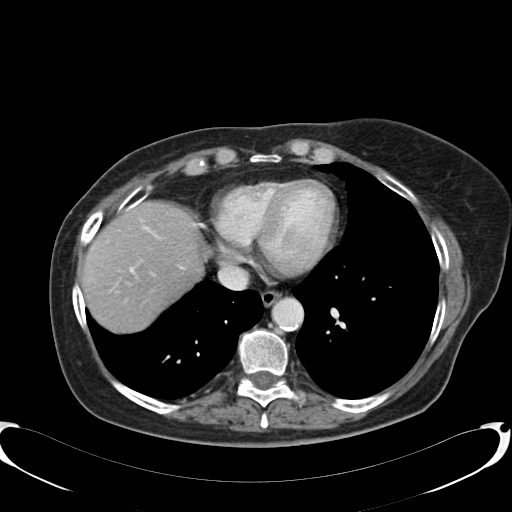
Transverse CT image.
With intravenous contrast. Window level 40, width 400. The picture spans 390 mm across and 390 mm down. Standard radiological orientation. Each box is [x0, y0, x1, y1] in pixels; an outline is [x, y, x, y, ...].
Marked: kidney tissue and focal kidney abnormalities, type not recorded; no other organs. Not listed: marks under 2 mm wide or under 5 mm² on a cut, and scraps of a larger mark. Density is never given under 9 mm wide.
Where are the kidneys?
This slice is roughly 8 cm above the level of the kidney and shows no kidney.
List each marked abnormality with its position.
None.